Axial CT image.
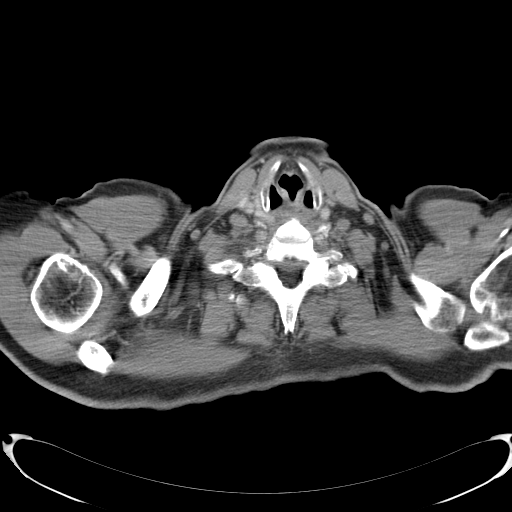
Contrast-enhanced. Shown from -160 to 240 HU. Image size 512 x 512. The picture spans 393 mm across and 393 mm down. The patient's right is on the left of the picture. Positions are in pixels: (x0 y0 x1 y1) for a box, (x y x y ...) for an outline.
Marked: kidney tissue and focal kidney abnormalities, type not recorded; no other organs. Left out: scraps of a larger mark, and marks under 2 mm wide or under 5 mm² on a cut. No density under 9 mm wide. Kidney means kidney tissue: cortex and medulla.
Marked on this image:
This slice is about 31 cm above the level of the kidneys and shows no kidney.